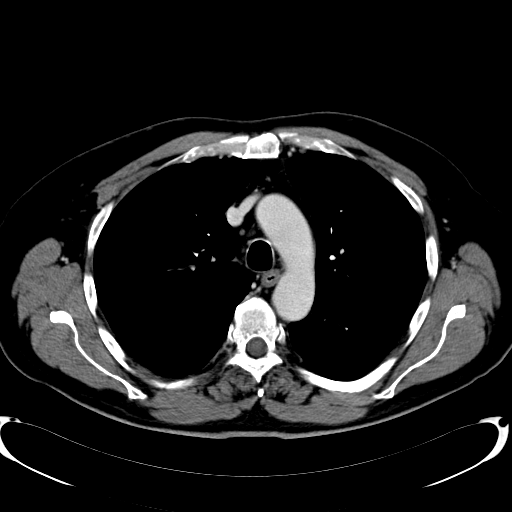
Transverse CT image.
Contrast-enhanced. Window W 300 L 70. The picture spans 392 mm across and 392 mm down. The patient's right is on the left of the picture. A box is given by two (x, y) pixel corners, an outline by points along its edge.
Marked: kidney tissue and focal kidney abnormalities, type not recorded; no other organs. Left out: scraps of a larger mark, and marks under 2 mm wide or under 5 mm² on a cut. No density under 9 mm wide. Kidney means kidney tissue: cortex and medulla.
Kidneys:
The slice lies above the level of the kidneys, by roughly 19 cm; no kidney tissue is cut.